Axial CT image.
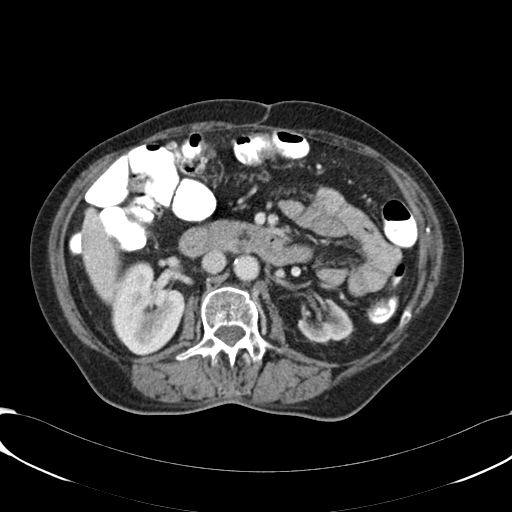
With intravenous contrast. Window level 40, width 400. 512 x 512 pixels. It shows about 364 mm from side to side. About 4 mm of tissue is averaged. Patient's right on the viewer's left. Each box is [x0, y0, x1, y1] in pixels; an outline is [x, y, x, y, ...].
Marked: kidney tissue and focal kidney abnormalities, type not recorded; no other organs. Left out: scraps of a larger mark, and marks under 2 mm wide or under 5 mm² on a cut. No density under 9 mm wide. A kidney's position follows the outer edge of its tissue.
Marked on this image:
Right kidney tissue: [111, 262, 187, 357]. Left kidney tissue: [297, 298, 354, 344], cut through its mid portion.
No focal abnormality is marked in either kidney on this image.